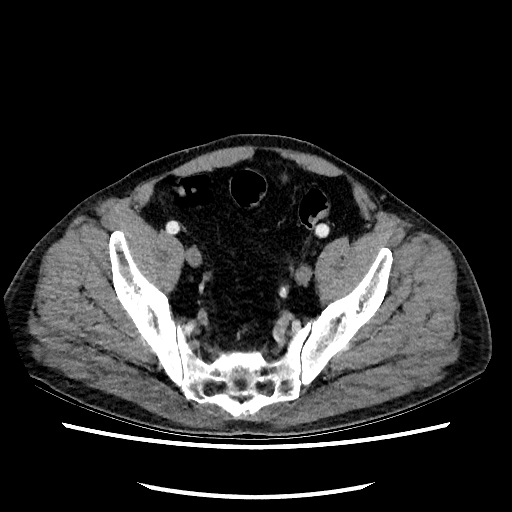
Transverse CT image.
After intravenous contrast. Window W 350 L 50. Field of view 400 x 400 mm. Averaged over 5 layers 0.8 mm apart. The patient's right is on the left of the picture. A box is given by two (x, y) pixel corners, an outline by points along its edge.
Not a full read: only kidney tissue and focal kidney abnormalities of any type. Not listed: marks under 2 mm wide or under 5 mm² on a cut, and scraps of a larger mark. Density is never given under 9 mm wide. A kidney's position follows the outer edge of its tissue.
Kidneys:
No kidney is on this slice, which lies roughly 12 cm below the level of the kidneys.